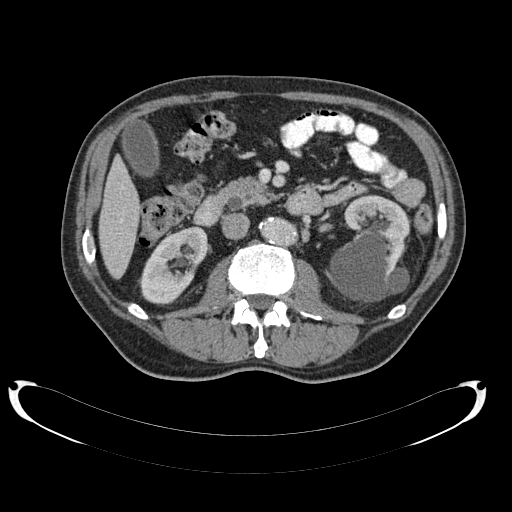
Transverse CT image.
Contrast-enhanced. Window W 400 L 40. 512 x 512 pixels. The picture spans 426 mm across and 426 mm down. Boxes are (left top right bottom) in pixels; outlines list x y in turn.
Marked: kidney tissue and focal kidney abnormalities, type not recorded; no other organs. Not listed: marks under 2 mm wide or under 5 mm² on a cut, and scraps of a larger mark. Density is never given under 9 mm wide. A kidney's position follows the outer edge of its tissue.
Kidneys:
Right kidney tissue: outline (191 227 198 227 202 229 207 236 207 251 201 263 195 265 192 263 193 251 186 244 182 244 180 246 180 253 167 263 167 271 173 276 183 276 190 269 193 269 194 276 192 280 184 290 169 304 159 305 148 301 144 298 142 293 141 277 150 256 155 251 160 242 166 237). Left kidney tissue: outline (364 196 377 196 385 198 399 205 407 215 410 223 410 232 405 239 405 246 400 262 397 268 390 273 387 272 387 267 390 258 386 255 386 250 384 246 386 240 383 237 383 234 389 228 387 219 381 213 375 213 362 222 362 227 360 231 353 230 346 221 346 209 355 200).
6.9 x 6.0 cm lesion of the left kidney, outline (370 233 379 233 383 235 386 239 384 245 386 249 386 254 388 257 390 257 387 268 387 274 388 275 392 270 397 267 405 267 409 272 410 282 407 289 402 293 399 293 395 296 389 296 385 300 382 300 381 302 361 303 340 294 338 290 333 286 329 272 329 263 332 255 336 250 348 244 349 242 354 242 356 239); mean about 10 HU, near water density, hypodense to the adjacent parenchyma (105 HU).
No lesion is recorded in the right kidney on this cut.